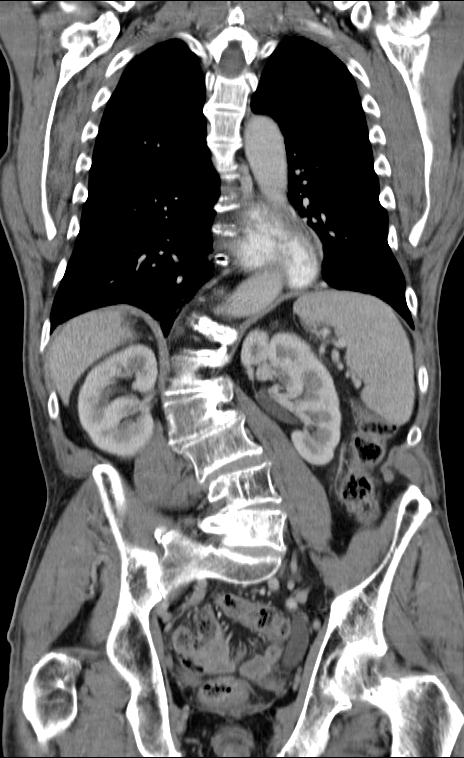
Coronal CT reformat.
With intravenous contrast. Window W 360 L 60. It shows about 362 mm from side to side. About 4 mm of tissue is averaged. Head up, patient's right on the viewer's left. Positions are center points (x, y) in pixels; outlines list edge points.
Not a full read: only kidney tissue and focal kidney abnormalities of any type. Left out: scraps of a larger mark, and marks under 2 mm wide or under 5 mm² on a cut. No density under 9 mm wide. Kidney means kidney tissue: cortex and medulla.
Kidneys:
Right kidney tissue: outline (134, 346) (145, 346) (150, 349) (155, 356) (157, 376) (154, 386) (150, 391) (144, 394) (133, 387) (135, 380) (133, 377) (116, 379) (110, 385) (107, 391) (108, 402) (112, 403) (122, 396) (133, 395) (141, 404) (143, 404) (149, 409) (154, 420) (154, 429) (150, 439) (142, 449) (139, 450) (133, 457) (123, 458) (108, 453) (95, 445) (86, 431) (83, 429) (81, 422) (79, 420) (78, 398) (84, 381) (94, 367) (110, 356) (118, 352) (121, 352) (129, 347). Left kidney tissue: outline (254, 331) (264, 332) (270, 339) (279, 333) (288, 333) (296, 336) (308, 346) (329, 372) (338, 394) (339, 408) (341, 413) (341, 425) (339, 443) (334, 451) (334, 456) (332, 460) (328, 464) (324, 466) (315, 466) (310, 464) (304, 457) (302, 457) (293, 444) (293, 431) (301, 430) (305, 425) (296, 412) (296, 406) (294, 401) (290, 396) (285, 395) (283, 389) (280, 387) (277, 381) (272, 380) (270, 378) (271, 368) (269, 364) (266, 361) (264, 361) (260, 365) (254, 367) (243, 366) (241, 359) (243, 344) (247, 337).
No focal lesion is recorded in either kidney on this cut.